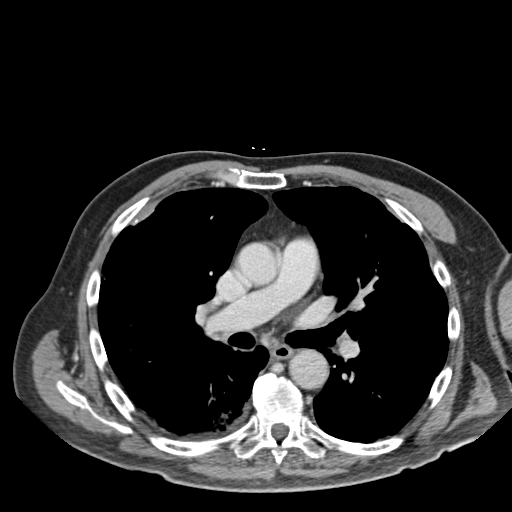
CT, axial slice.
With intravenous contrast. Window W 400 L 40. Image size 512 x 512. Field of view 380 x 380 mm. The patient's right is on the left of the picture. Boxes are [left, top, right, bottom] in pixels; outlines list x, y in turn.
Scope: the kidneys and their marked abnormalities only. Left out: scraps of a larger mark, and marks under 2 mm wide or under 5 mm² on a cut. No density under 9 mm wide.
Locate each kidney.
The slice lies above the level of the kidney, by roughly 15 cm; no kidney tissue is cut.
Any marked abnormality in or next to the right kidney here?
No.
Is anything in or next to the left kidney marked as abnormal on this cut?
No.